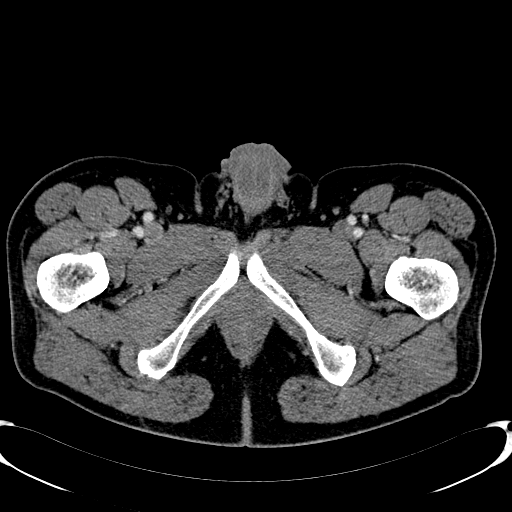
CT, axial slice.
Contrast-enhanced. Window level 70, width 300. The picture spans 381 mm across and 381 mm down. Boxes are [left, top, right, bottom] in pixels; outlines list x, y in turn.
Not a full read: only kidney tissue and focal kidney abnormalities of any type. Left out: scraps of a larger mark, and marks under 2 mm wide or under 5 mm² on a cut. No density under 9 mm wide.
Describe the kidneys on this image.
The slice lies below the level of the kidneys, by roughly 25 cm; no kidney tissue is cut.